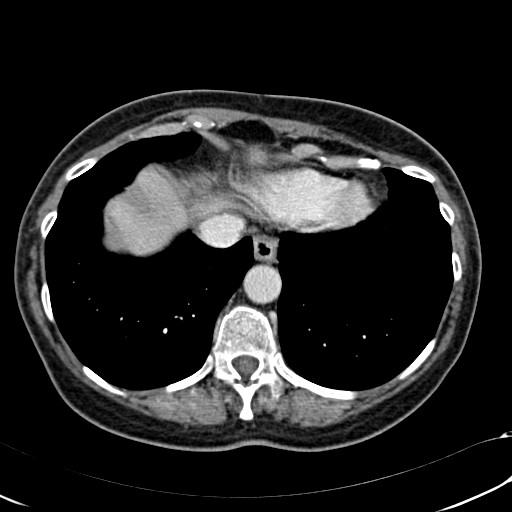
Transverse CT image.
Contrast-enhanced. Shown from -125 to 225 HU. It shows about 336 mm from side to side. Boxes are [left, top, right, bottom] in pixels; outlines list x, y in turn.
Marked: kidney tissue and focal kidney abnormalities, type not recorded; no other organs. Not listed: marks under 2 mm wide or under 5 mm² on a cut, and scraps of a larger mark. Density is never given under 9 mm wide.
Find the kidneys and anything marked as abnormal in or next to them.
This slice is roughly 5 cm above the level of the kidneys and shows no kidney.